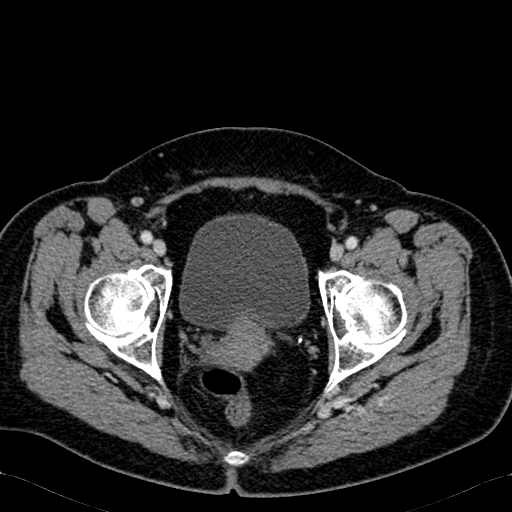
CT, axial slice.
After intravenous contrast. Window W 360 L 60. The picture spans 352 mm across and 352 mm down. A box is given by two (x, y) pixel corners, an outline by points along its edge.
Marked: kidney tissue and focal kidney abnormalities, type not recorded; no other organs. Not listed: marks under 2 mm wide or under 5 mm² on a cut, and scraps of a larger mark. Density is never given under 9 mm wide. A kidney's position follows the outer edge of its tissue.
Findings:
The slice lies below the level of the kidney, by about 15 cm; no kidney tissue is cut.